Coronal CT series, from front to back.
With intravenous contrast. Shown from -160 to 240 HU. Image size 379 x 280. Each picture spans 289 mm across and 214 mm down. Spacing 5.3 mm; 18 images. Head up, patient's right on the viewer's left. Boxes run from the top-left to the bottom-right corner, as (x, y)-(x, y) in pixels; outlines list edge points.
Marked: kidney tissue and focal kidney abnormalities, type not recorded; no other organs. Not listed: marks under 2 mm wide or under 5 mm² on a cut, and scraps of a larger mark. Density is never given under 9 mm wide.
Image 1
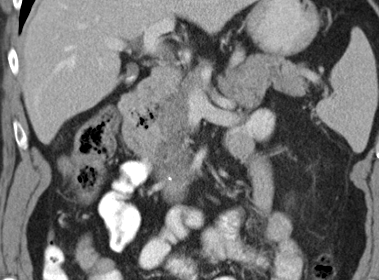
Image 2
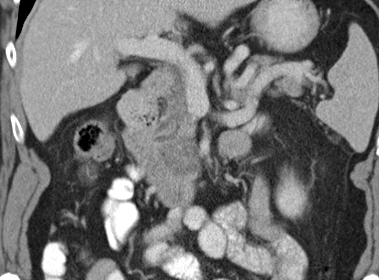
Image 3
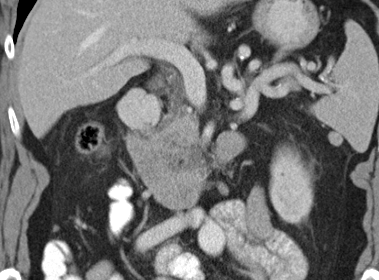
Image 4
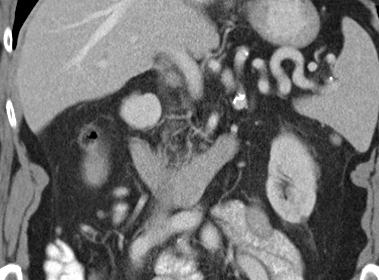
The left kidney comes into view on image 2. Right kidney: first seen on image 4. The left kidney has an abnormality of 6 x 4 mm, lower pole, on image 4 at (299, 215)-(309, 223).
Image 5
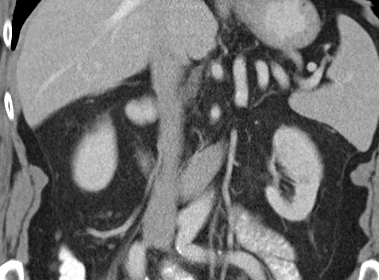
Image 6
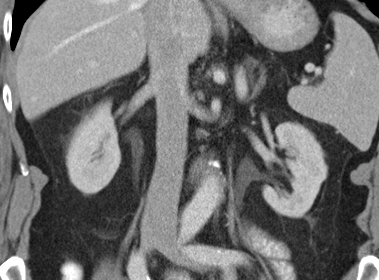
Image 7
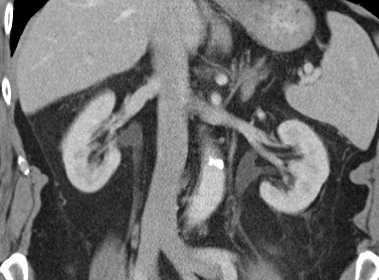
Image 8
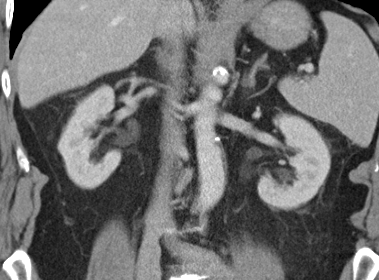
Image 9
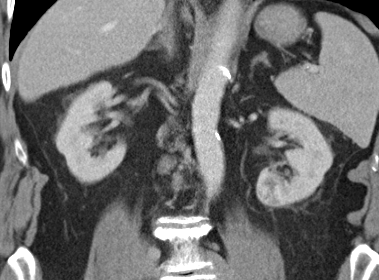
Image 5: right kidney (73, 121)-(118, 193) and left kidney (264, 124)-(325, 223). An abnormality on the left continues beyond image 9.
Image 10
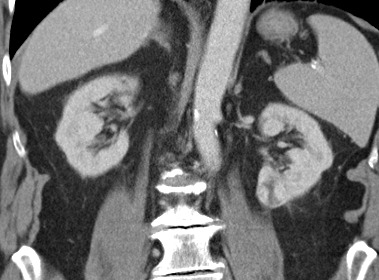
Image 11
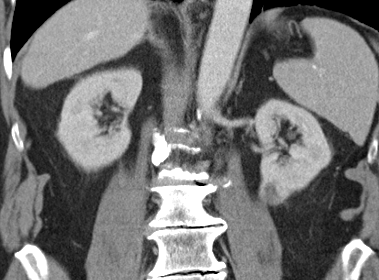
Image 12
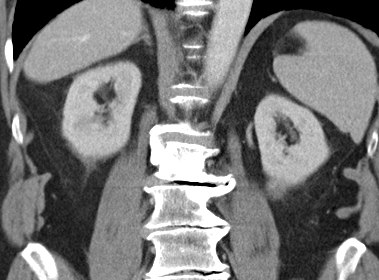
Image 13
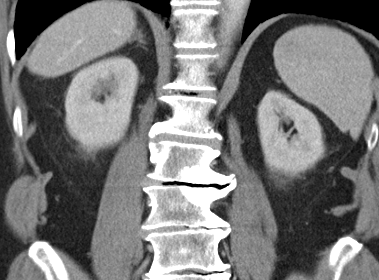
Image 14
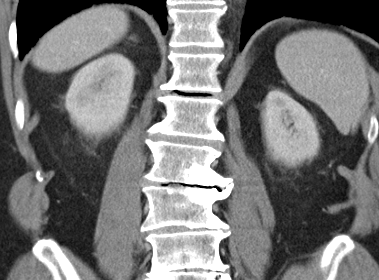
Image 10: right kidney (53, 73)-(139, 178) and left kidney outline (271, 103) (286, 104) (297, 108) (312, 117) (320, 127) (333, 154) (333, 162) (331, 166) (322, 174) (319, 181) (303, 195) (294, 199) (291, 199) (290, 184) (278, 176) (269, 176) (261, 182) (258, 182) (260, 170) (264, 164) (269, 164) (280, 172) (284, 173) (289, 168) (291, 163) (291, 161) (288, 156) (289, 151) (292, 148) (302, 148) (305, 143) (303, 137) (294, 128) (287, 128) (274, 136) (264, 136) (261, 129) (261, 117) (264, 109). 27 x 25 mm abnormality of the left kidney, posteromedial part, at the junction of the lower pole and mid portion, seen from image 8 to 12; on image 10 it is at outline (268, 176) (280, 176) (290, 183) (291, 197) (281, 207) (278, 208) (264, 207) (259, 202) (256, 196) (258, 183); average density 100 HU.
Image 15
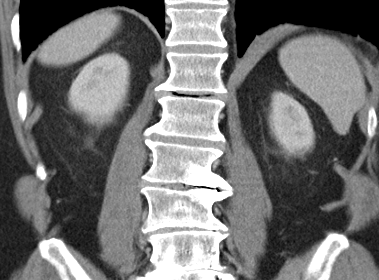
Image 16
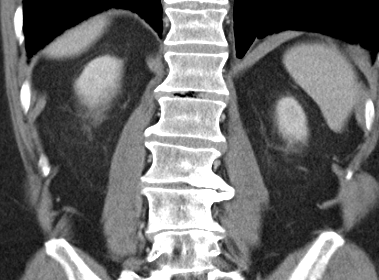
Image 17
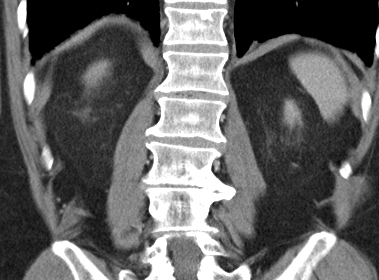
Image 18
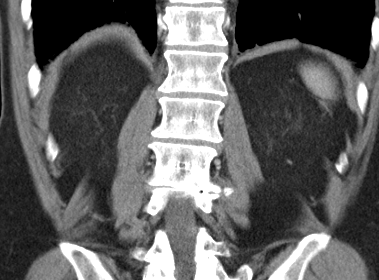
On image 15, right kidney (67, 50)-(131, 126) and left kidney (268, 89)-(317, 156). No abnormality is marked on images 15 to 18. The left kidney ends on image 17. The right kidney ends on image 17.
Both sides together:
The right kidney measures about 12 cm from pole to pole (tissue volume about 140 mL), with no marked abnormalities.
Left kidney: about 12 cm long, about 140 mL of kidney tissue, two marked abnormalities.